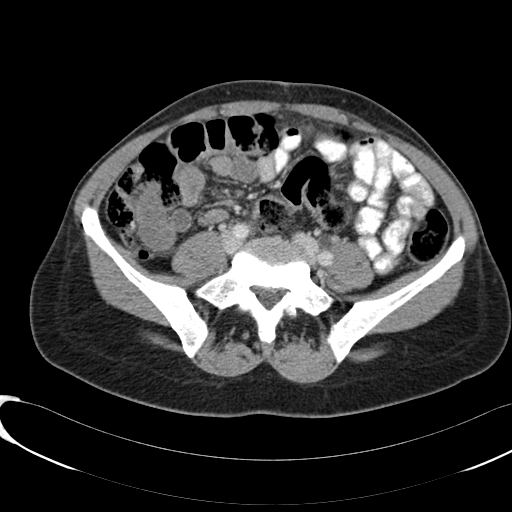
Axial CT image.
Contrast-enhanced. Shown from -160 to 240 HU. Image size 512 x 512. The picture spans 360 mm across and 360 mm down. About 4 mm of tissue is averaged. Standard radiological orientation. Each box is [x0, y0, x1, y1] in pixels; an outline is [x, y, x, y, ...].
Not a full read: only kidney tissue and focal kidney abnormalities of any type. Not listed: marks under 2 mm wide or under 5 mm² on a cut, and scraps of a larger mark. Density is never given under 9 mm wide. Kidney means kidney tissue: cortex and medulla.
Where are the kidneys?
No kidney is on this slice, which lies about 4 cm below the level of the kidneys.
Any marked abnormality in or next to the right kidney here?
No.
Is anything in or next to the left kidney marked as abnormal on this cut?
No.